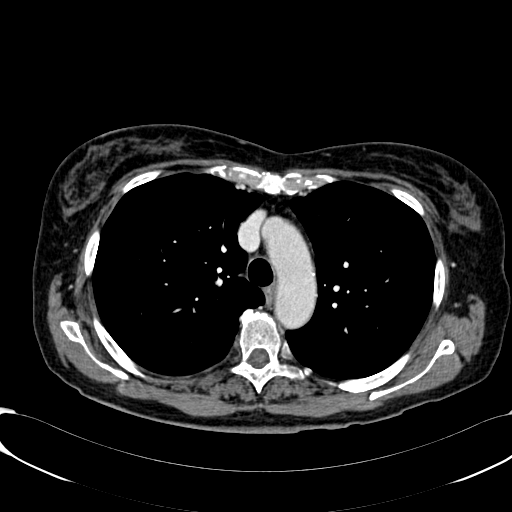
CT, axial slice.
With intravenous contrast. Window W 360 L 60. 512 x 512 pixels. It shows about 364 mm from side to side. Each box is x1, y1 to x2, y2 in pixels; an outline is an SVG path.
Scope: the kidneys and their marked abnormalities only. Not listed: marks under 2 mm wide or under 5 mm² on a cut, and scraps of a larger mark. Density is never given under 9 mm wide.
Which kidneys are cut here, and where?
No kidney is on this slice, which lies roughly 20 cm above the level of the kidneys.
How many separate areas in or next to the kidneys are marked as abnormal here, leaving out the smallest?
None.